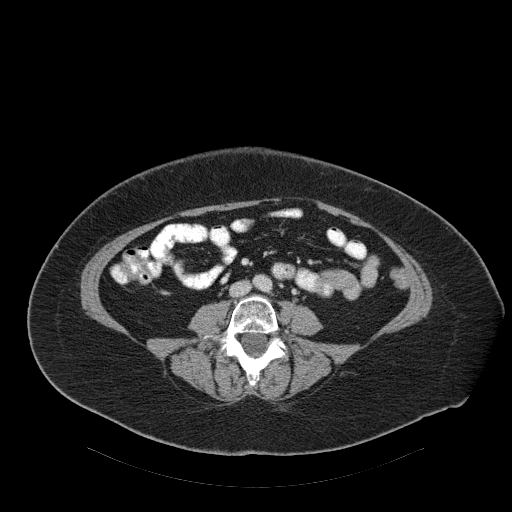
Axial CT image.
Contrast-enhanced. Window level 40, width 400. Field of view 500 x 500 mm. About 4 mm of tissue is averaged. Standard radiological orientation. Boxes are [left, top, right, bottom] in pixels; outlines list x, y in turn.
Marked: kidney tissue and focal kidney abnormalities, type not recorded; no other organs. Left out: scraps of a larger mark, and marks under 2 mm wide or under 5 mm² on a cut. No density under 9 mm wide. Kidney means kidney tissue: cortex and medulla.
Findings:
No kidney is on this slice, which lies roughly 3 cm below the level of the kidneys.